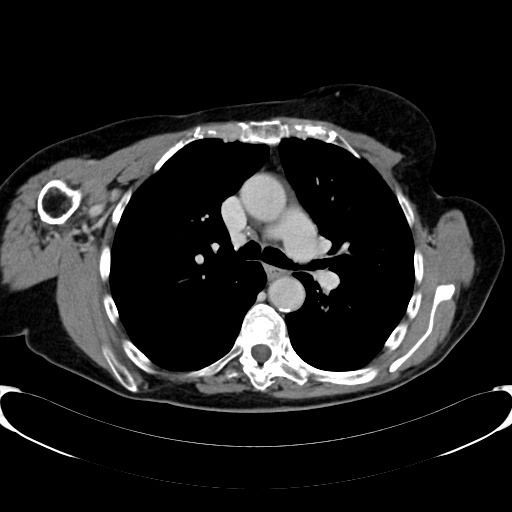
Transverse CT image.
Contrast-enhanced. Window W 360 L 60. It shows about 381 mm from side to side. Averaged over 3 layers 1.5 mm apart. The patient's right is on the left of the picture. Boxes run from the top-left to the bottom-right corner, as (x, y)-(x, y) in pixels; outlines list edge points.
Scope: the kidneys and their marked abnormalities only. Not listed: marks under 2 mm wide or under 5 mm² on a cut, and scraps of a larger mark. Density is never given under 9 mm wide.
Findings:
No kidney is on this slice, which lies roughly 12 cm above the level of the kidneys.